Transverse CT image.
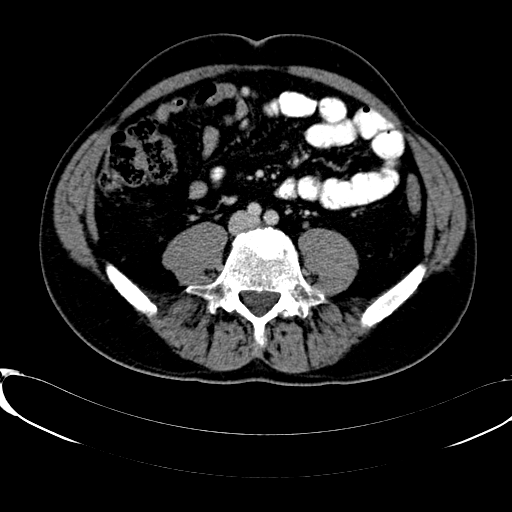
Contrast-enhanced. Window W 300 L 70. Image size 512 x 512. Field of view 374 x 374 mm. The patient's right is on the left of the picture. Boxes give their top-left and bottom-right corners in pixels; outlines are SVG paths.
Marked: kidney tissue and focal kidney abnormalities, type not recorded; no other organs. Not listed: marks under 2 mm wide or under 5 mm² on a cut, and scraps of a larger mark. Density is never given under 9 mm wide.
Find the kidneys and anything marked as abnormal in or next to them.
The slice lies below the level of the kidneys, by roughly 4 cm; no kidney tissue is cut.